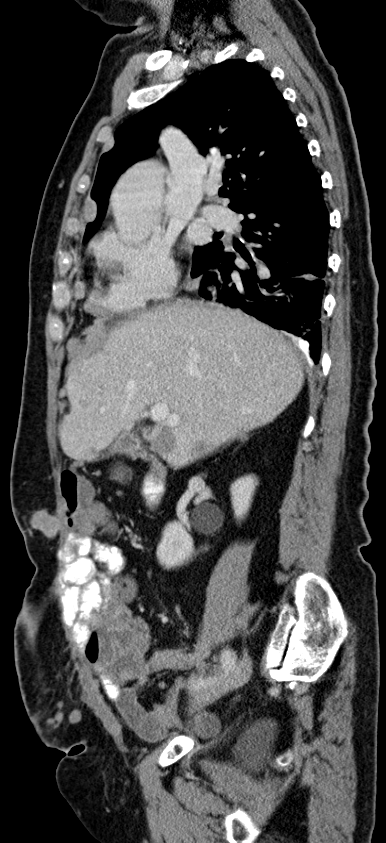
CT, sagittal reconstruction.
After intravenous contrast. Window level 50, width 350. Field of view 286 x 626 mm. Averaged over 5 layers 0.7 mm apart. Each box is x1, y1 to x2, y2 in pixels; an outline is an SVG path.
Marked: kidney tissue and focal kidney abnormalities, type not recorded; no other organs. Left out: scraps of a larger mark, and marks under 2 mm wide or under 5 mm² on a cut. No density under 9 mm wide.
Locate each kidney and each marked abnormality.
Right kidney tissue: in two parts, outline M173 521L180 522L184 526L185 530L192 539V549L194 553L190 556V558L186 561L183 566L167 567L158 558V544L159 539L165 530V527L167 524Z and outline M245 475H256L257 476V483L256 489L251 498V502L249 504V511L243 519H238L236 513L233 510L232 494L229 488L238 478H241Z.
No focal abnormality is marked in the right kidney on this image.